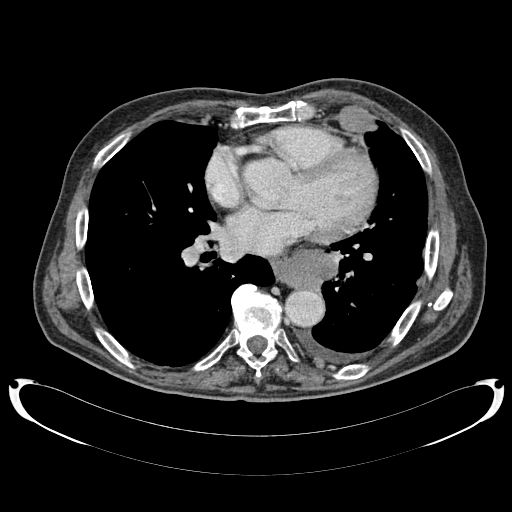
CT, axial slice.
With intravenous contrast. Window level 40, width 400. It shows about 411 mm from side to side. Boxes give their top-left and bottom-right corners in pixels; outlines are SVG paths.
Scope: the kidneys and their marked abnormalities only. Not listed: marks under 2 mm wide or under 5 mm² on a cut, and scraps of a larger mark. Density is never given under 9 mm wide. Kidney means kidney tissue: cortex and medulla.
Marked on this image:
This slice is roughly 11 cm above the level of the kidneys and shows no kidney.